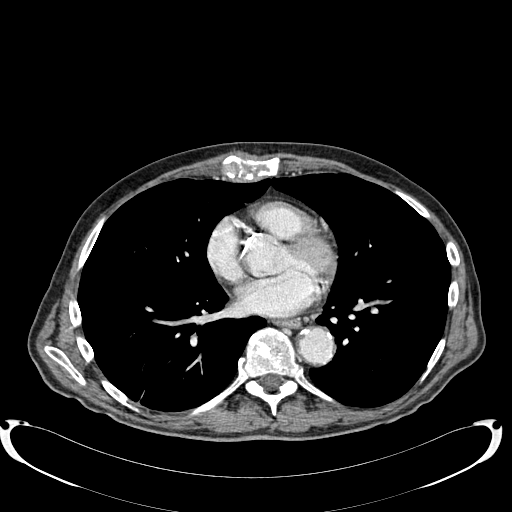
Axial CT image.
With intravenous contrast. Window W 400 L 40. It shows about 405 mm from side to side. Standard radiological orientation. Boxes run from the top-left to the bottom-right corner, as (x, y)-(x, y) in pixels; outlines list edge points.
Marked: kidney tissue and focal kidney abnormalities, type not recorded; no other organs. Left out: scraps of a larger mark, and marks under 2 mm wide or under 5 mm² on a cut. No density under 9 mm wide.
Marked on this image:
No kidney is on this slice, which lies about 13 cm above the level of the kidney.